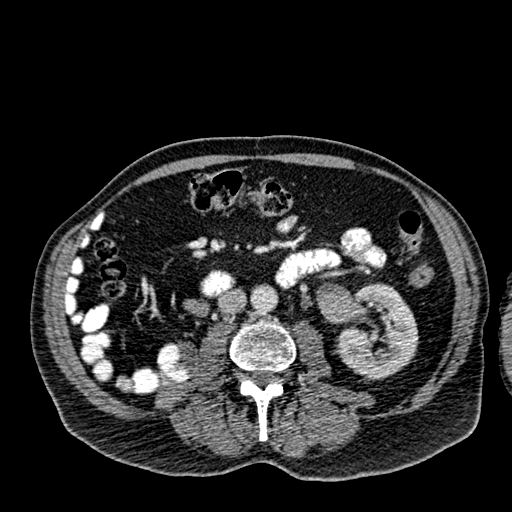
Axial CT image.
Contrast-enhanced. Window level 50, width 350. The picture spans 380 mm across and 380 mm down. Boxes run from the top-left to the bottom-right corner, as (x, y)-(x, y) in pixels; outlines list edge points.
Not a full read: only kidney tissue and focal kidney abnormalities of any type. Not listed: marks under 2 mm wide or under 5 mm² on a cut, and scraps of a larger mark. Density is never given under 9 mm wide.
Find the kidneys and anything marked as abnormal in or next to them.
The right kidney is not seen on this cut. Left kidney (333, 282)-(420, 382).